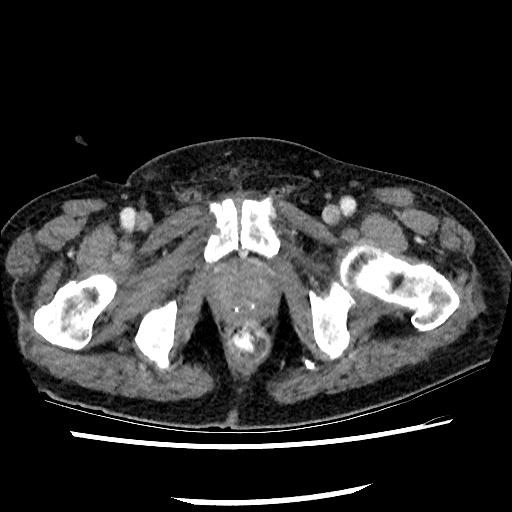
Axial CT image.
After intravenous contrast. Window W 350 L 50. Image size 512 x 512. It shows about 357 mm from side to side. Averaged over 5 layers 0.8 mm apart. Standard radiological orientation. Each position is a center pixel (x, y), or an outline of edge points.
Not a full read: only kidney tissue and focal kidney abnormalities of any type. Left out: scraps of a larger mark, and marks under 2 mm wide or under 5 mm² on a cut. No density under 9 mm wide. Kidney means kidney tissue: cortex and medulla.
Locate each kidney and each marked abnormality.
This slice is roughly 14 cm below the level of the kidneys and shows no kidney.